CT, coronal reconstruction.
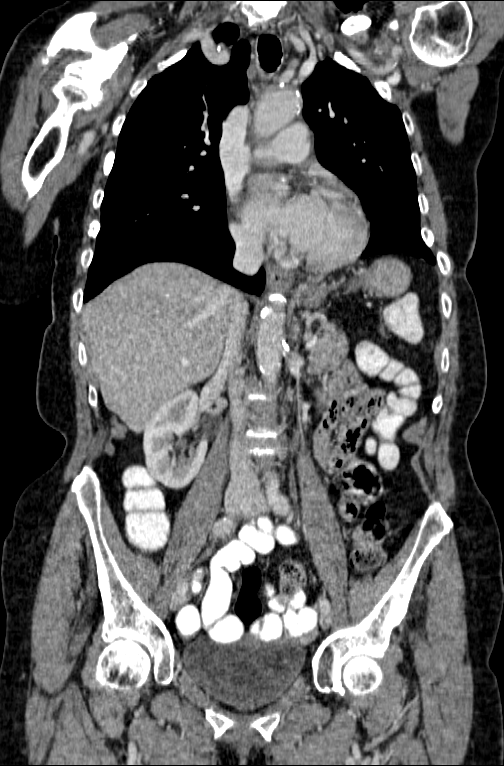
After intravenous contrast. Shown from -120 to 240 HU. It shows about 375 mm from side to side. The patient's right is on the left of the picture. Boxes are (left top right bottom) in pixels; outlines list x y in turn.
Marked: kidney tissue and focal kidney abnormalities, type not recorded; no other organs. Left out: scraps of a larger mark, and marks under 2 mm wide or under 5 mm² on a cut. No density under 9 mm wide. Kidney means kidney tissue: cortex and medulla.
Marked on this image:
Right kidney tissue: outline (183 391 196 391 198 398 197 420 193 426 179 427 179 432 175 432 172 437 172 447 168 451 167 454 172 457 175 461 179 461 195 451 202 441 208 445 208 452 198 472 195 475 194 480 182 490 170 490 160 482 155 480 145 456 143 448 144 437 146 429 155 415 156 411). The left kidney is not seen on this cut.
No focal abnormality is marked in the right kidney on this image.